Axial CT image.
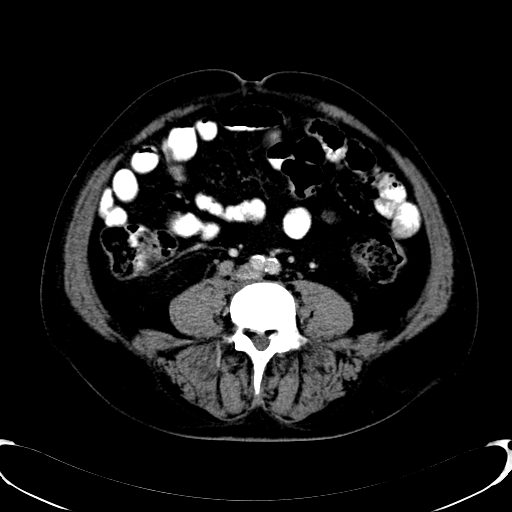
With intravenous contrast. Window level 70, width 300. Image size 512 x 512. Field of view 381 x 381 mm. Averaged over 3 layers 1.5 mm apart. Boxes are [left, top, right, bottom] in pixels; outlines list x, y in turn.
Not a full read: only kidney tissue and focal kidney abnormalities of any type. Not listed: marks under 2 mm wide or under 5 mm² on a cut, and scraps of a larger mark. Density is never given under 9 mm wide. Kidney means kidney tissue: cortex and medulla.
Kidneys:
This slice is less than 3 cm below the level of the kidneys and shows no kidney.